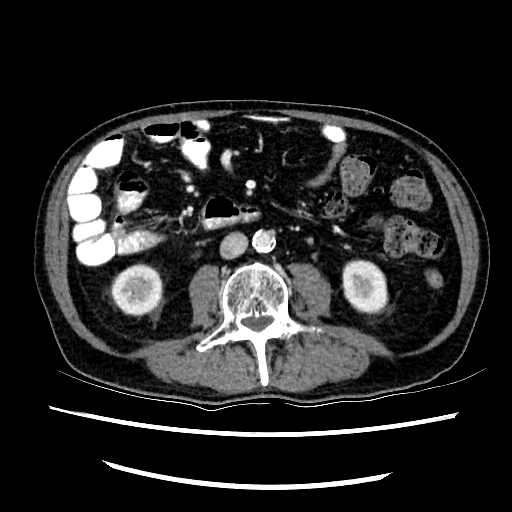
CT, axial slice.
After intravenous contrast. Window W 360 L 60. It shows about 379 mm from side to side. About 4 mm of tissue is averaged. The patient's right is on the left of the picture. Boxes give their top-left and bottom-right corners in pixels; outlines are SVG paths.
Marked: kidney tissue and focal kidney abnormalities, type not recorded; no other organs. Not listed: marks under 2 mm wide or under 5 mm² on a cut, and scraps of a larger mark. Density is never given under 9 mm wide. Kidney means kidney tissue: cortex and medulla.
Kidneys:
The right renal parenchyma is at x1=110 y1=263 x2=164 y2=317, at the level of its lower pole. The left renal parenchyma is at x1=341 y1=257 x2=388 y2=314, cut through its lower pole.
No focal abnormality is marked in either kidney on this image.